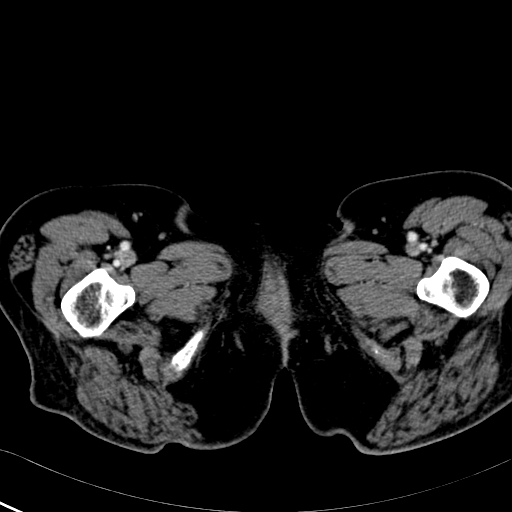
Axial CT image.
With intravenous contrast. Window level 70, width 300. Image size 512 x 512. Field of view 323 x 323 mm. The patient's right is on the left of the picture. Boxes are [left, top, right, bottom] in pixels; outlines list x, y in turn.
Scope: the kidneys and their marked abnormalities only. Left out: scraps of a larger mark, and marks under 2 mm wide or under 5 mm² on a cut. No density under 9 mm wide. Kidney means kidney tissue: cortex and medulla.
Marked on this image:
The slice lies below the level of the kidneys, by about 22 cm; no kidney tissue is cut.